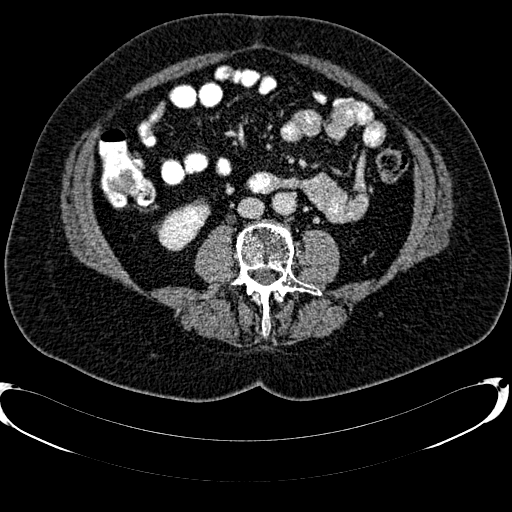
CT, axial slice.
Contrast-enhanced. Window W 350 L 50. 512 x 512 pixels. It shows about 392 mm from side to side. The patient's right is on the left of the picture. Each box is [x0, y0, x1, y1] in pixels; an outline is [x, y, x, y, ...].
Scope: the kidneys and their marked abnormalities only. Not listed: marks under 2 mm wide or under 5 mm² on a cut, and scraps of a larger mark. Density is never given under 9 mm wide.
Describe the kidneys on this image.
Right kidney tissue: outline [199, 202, 204, 202, 209, 206, 209, 214, 200, 229, 197, 231, 195, 238, 180, 249, 172, 249, 163, 244, 161, 229, 163, 222, 166, 220, 166, 218, 180, 209, 186, 208, 189, 205, 198, 204], at the level of its lower third. The left kidney is not seen on this cut.
No focal abnormality is recorded in the right kidney on this cut.